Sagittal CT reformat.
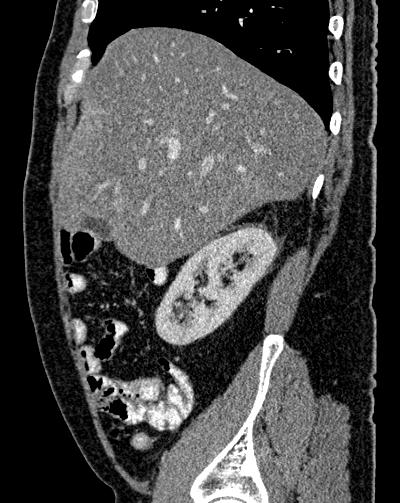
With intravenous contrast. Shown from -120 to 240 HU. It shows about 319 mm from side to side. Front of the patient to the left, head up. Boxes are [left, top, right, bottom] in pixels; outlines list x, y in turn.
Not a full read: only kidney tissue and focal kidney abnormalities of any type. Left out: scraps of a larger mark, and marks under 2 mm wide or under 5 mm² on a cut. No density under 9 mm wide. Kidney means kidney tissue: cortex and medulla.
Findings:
Right kidney [154, 225, 279, 348].
No focal abnormality is marked in the right kidney on this image.